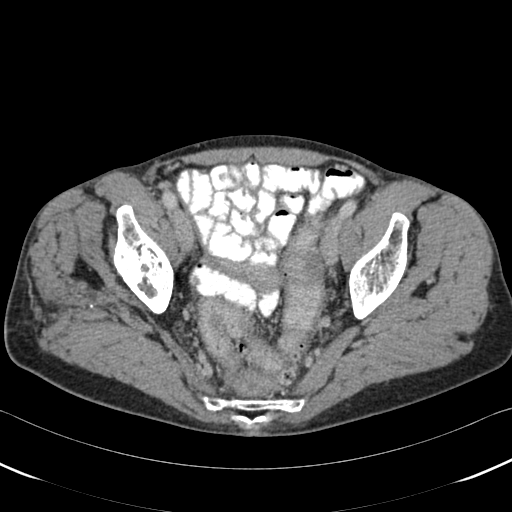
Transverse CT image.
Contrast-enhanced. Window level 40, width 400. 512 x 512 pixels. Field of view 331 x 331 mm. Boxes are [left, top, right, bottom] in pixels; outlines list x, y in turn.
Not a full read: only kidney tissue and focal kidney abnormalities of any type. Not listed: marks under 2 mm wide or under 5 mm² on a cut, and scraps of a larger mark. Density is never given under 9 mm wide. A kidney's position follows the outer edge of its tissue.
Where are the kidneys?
The slice lies below the level of the kidneys, by roughly 7 cm; no kidney tissue is cut.
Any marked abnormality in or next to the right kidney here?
No.
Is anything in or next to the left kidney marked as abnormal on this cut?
No.